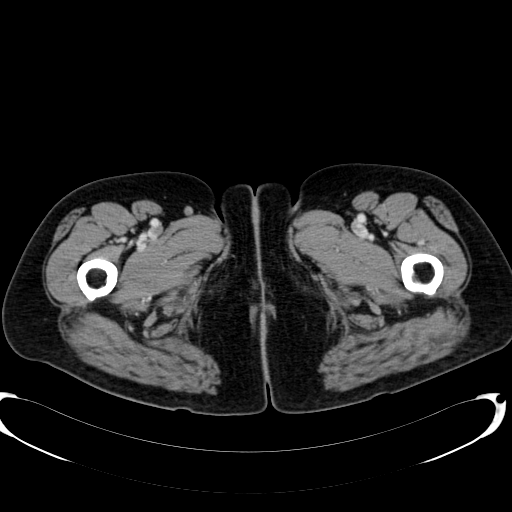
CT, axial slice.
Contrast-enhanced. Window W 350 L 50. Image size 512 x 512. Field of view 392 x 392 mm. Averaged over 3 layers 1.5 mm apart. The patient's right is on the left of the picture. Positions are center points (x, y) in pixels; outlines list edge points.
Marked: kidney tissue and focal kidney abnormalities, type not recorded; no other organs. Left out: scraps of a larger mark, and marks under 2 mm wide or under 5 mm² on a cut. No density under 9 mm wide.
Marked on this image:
No kidney is on this slice, which lies about 24 cm below the level of the kidneys.